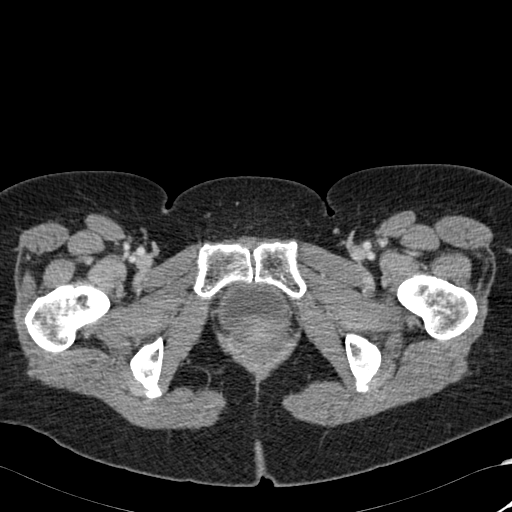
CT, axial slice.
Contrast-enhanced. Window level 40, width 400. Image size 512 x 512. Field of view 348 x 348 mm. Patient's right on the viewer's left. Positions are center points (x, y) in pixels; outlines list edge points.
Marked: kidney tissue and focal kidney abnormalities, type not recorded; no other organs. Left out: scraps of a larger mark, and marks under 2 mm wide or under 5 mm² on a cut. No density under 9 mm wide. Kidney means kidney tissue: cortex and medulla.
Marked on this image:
This slice is about 17 cm below the level of the kidneys and shows no kidney.